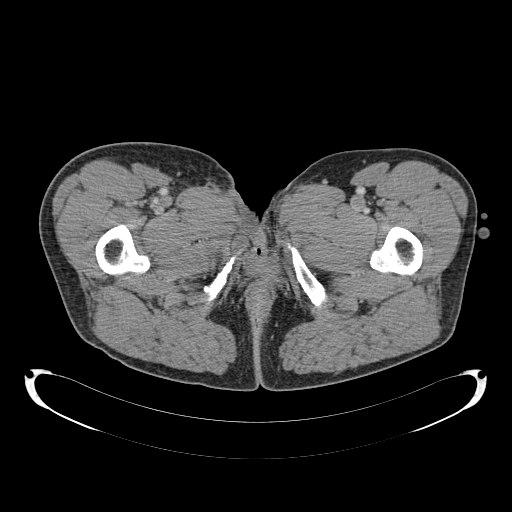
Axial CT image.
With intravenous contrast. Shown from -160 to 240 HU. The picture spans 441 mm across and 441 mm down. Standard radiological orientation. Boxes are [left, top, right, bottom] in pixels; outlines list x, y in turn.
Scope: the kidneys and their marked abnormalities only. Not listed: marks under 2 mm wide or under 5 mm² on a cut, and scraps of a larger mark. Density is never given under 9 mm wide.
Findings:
This slice is roughly 22 cm below the level of the kidneys and shows no kidney.